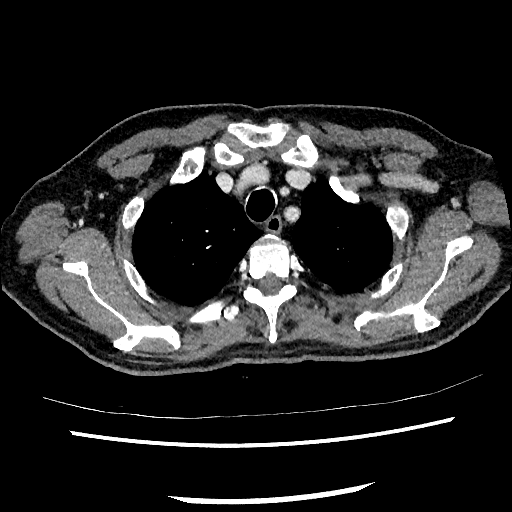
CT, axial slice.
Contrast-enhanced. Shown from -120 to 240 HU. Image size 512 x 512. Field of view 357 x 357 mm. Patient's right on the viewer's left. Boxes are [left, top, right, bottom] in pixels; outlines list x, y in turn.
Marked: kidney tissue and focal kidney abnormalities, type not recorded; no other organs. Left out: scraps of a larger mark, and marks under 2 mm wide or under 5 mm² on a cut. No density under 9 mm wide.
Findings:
The slice lies above the level of the kidneys, by about 22 cm; no kidney tissue is cut.